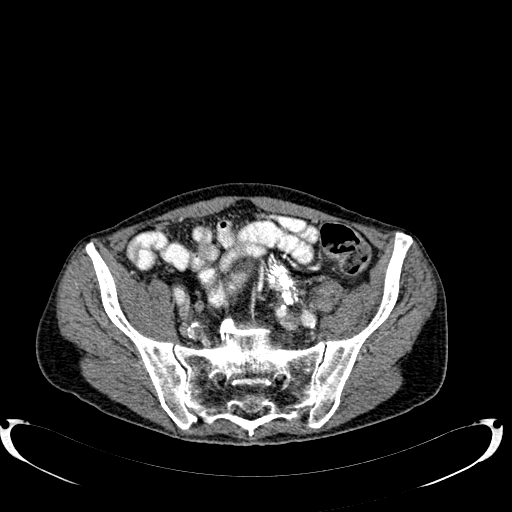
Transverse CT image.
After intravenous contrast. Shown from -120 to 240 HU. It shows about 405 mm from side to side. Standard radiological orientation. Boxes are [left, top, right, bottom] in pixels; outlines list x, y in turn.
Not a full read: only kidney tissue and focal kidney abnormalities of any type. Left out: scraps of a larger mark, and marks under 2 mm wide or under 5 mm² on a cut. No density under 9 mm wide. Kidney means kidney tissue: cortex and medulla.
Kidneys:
No kidney is on this slice, which lies roughly 7 cm below the level of the kidney.